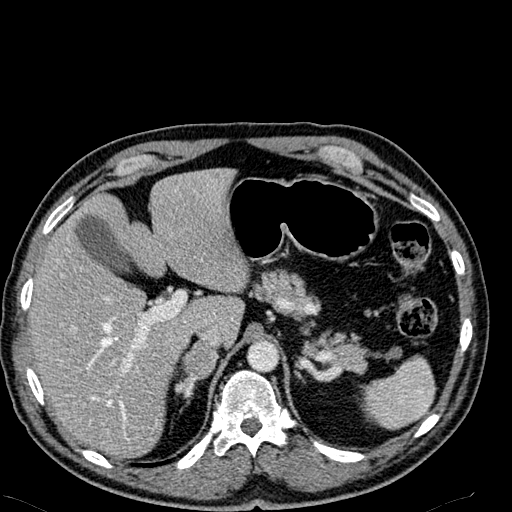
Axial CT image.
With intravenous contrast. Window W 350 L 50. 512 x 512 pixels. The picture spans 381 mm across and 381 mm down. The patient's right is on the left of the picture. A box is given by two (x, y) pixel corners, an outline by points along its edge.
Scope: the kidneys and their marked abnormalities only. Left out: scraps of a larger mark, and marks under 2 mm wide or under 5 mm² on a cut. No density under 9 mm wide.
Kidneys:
No kidney is on this slice, which lies less than 3 cm above the level of the kidneys.